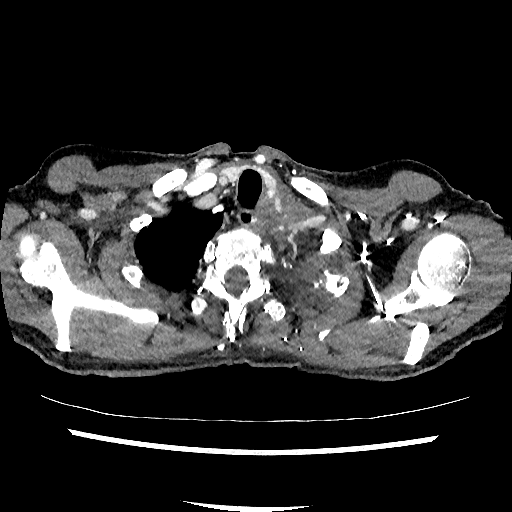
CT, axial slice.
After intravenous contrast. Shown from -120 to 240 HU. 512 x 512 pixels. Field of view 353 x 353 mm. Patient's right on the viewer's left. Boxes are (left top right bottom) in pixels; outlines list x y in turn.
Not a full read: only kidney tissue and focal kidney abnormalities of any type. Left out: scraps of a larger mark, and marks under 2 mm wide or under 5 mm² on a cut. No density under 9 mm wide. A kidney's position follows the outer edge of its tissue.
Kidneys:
This slice is about 22 cm above the level of the kidneys and shows no kidney.